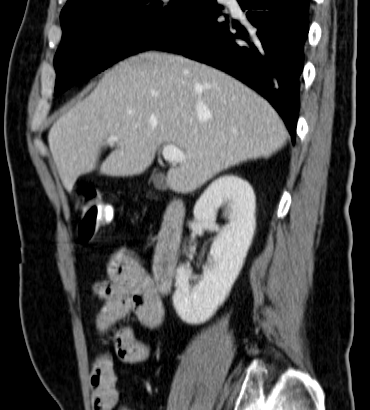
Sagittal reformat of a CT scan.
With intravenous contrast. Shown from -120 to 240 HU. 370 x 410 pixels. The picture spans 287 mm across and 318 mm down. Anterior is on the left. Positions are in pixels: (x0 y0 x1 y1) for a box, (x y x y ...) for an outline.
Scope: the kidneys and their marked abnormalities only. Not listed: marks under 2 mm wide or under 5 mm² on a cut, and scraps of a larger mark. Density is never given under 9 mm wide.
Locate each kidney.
Right kidney tissue: (171 172 257 326).
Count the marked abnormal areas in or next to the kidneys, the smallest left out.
None.
No focal abnormality is marked in the right kidney on this image.